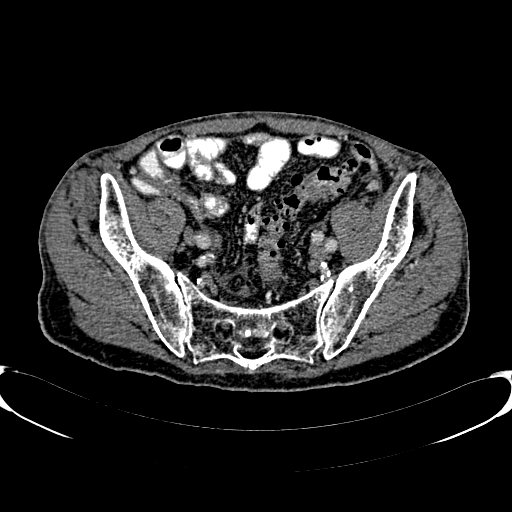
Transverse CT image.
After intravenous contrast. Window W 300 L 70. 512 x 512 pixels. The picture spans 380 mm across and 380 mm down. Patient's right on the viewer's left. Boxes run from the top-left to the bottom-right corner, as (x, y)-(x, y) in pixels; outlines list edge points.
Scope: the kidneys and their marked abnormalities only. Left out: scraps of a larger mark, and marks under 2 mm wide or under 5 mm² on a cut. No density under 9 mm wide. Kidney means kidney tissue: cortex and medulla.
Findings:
The slice lies below the level of the kidneys, by about 13 cm; no kidney tissue is cut.